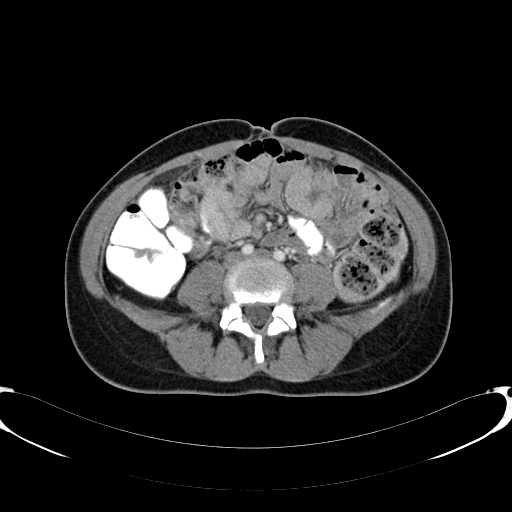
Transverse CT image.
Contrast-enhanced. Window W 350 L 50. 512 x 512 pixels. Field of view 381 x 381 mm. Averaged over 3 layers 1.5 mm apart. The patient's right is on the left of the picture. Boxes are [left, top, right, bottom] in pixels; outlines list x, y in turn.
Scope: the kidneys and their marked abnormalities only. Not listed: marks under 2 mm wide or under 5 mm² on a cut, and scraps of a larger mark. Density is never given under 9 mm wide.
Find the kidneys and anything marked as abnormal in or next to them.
This slice is less than 3 cm below the level of the kidneys and shows no kidney.